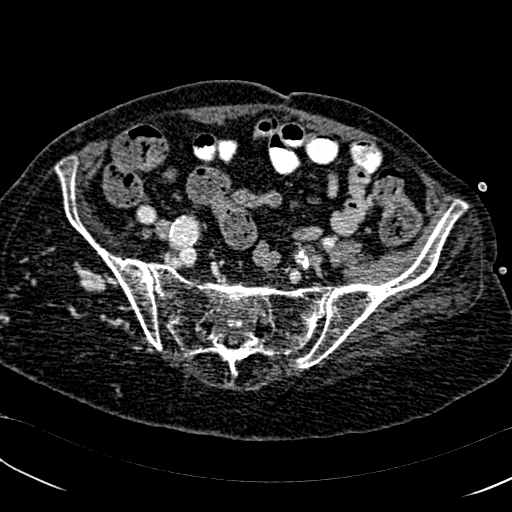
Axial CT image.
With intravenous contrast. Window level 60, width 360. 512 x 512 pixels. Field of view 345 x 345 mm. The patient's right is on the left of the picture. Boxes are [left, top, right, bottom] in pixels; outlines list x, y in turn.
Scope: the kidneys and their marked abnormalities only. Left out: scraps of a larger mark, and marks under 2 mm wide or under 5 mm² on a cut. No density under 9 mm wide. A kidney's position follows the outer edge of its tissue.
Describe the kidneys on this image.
The slice lies below the level of the kidney, by roughly 10 cm; no kidney tissue is cut.